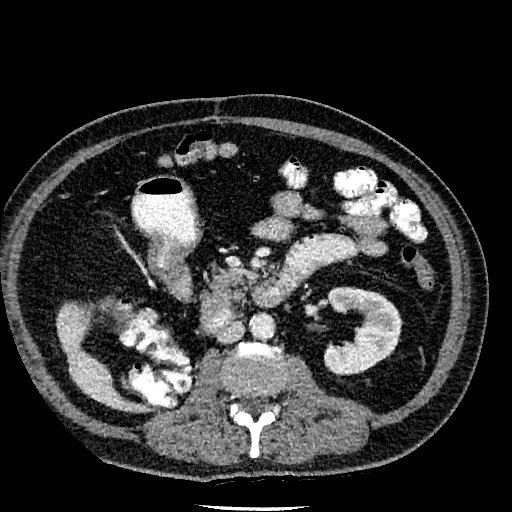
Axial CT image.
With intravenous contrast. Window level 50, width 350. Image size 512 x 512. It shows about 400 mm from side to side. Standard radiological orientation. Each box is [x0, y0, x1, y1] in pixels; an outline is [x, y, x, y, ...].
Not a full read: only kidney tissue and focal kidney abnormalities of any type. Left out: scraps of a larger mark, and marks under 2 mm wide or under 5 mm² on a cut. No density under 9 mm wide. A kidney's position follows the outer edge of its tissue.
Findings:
There is no right kidney. Left kidney tissue: outline [338, 288, 354, 288, 381, 296, 395, 308, 401, 320, 399, 338, 393, 351, 387, 357, 373, 365, 361, 371, 352, 373, 336, 373, 327, 366, 325, 360, 325, 354, 328, 348, 342, 348, 347, 345, 354, 344, 357, 341, 360, 331, 364, 326, 366, 320, 365, 317, 357, 310, 348, 309, 342, 311, 334, 307, 331, 302, 331, 293]; the slice crosses its mid portion.
The left kidney shows no marked focal abnormality here.